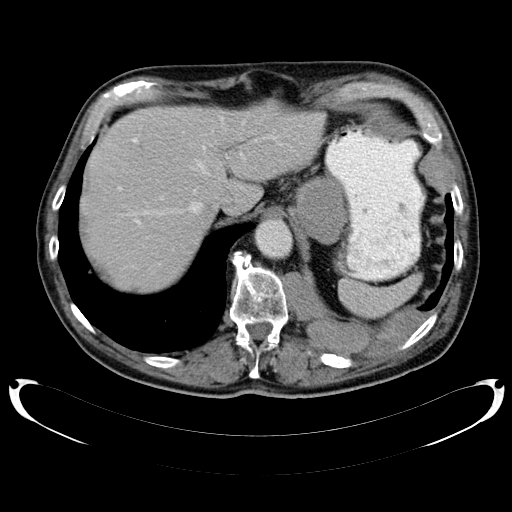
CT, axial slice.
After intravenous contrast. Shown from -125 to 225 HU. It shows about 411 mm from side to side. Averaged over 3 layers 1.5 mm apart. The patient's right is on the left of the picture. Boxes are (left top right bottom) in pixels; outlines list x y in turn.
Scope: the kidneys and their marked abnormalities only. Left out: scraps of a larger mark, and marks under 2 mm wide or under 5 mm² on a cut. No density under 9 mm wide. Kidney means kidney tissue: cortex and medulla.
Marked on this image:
No kidney is on this slice, which lies less than 3 cm above the level of the kidneys.